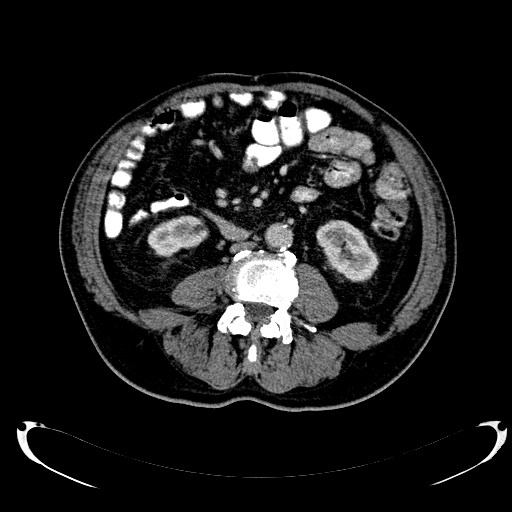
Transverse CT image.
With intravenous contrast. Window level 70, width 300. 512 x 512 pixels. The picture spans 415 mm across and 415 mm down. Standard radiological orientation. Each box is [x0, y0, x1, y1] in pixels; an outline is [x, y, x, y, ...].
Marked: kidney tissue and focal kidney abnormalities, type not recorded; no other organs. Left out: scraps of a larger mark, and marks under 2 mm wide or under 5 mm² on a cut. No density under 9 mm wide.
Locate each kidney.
Right kidney tissue: outline [181, 216, 199, 217, 202, 223, 194, 227, 194, 231, 197, 234, 198, 234, 200, 231, 203, 231, 207, 228, 207, 237, 195, 248, 182, 249, 172, 257, 158, 255, 153, 249, 150, 248, 151, 246, 147, 242, 147, 235, 161, 226, 166, 221, 165, 220, 181, 218], at the level of its lower third. Left kidney [314, 218, 381, 285]; the slice crosses its lower third.
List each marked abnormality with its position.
Abnormality of the right kidney, medial part, 10 x 8 mm, at [193, 222, 206, 235].